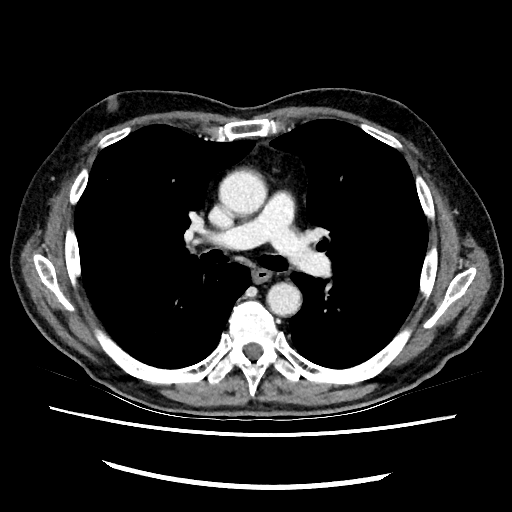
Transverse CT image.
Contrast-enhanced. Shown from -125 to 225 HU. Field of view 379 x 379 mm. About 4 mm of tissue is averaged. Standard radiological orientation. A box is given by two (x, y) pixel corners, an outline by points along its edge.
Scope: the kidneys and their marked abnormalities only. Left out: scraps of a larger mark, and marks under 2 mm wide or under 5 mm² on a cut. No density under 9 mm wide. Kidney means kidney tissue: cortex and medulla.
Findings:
This slice is about 16 cm above the level of the kidneys and shows no kidney.